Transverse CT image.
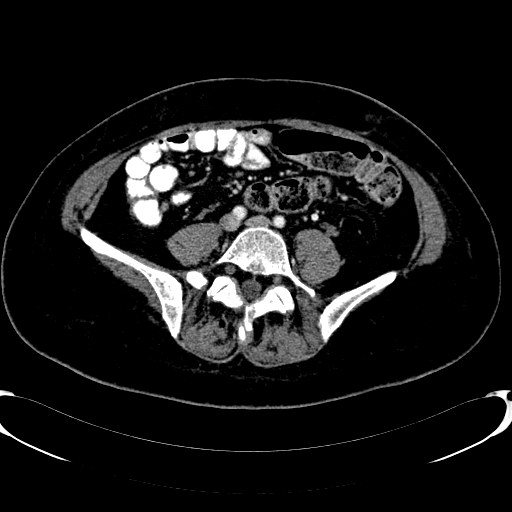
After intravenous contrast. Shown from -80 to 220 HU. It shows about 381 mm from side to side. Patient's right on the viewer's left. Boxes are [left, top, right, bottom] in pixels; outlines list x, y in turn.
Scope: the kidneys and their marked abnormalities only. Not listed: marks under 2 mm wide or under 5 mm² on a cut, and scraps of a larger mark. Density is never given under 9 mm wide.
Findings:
The slice lies below the level of the kidneys, by about 3 cm; no kidney tissue is cut.